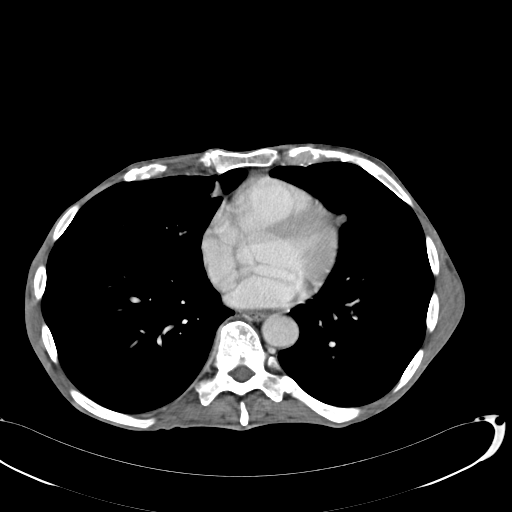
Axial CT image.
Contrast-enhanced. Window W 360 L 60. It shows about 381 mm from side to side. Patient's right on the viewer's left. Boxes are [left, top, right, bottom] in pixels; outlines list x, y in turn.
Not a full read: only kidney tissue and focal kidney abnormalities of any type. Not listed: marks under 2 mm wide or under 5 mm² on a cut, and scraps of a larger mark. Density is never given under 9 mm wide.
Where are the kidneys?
The slice lies above the level of the kidney, by roughly 15 cm; no kidney tissue is cut.
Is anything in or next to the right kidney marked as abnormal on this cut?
No.
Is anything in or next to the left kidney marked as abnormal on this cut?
No.